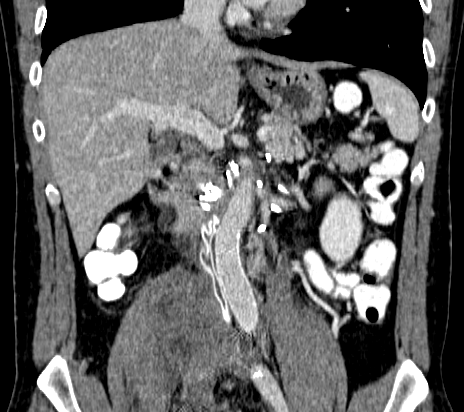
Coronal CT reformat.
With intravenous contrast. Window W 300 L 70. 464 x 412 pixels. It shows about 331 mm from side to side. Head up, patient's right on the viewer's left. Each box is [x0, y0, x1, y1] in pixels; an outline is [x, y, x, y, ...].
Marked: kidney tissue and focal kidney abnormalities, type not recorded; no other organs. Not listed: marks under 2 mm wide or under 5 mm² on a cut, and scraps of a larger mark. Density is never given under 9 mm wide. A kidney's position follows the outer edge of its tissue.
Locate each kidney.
The right kidney is barely touched by this cut. Left kidney tissue: [317, 194, 366, 267].
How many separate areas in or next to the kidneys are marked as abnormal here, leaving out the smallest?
None.
The left kidney shows no marked abnormality here.